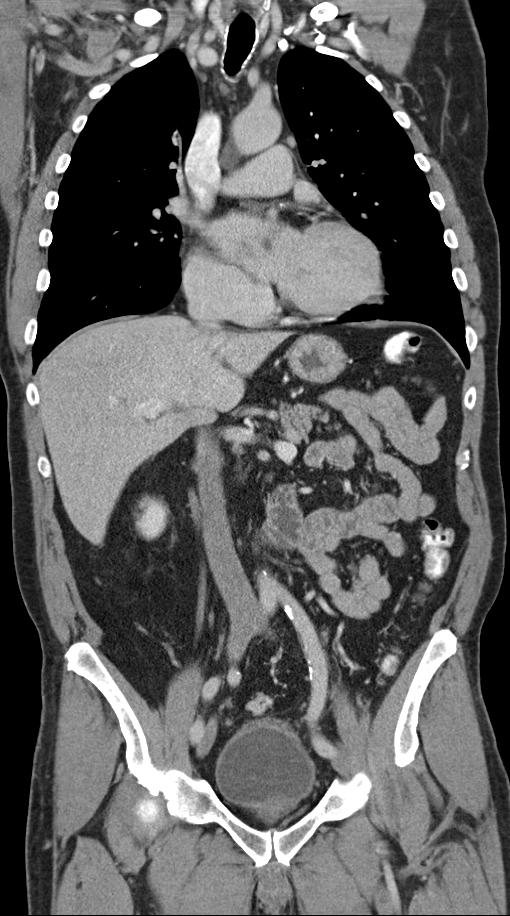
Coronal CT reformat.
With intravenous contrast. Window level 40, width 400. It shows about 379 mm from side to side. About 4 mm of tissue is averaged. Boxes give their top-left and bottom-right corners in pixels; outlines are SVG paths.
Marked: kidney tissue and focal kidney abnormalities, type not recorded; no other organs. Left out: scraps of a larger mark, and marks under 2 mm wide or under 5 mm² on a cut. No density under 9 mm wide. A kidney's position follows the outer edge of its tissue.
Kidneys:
Right kidney x1=136 y1=500 x2=168 y2=540. No left kidney on this image.
The right kidney shows no marked lesion here.